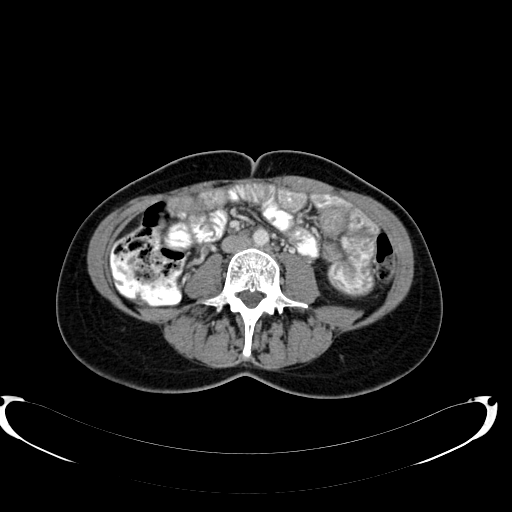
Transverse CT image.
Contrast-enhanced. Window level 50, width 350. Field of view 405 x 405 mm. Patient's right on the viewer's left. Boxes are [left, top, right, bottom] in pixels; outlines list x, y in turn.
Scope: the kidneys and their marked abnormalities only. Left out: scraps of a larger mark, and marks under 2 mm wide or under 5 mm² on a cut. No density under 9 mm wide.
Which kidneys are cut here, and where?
No kidney is on this slice, which lies less than 3 cm below the level of the kidney.
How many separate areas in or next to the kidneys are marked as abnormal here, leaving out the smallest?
None.